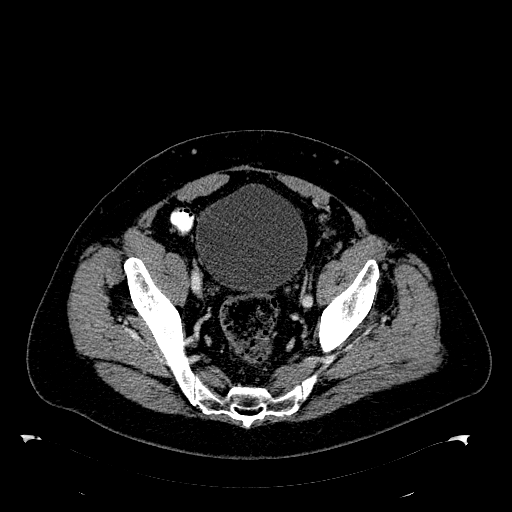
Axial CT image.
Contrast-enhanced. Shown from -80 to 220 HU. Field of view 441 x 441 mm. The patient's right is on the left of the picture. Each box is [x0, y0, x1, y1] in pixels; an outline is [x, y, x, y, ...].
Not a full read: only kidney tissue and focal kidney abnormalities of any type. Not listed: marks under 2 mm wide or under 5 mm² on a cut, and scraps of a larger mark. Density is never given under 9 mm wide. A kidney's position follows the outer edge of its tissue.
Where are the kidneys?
No kidney is on this slice, which lies about 13 cm below the level of the kidneys.
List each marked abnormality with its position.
None.